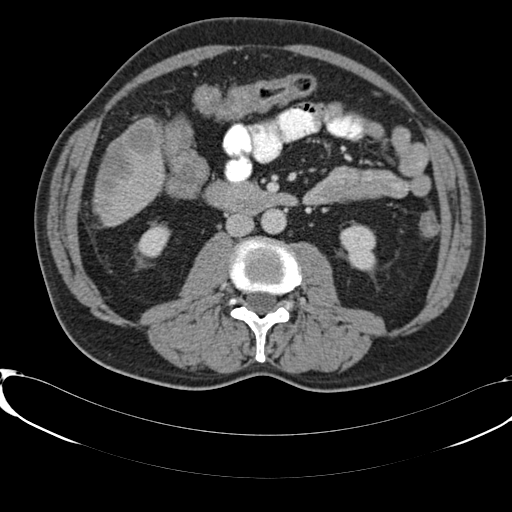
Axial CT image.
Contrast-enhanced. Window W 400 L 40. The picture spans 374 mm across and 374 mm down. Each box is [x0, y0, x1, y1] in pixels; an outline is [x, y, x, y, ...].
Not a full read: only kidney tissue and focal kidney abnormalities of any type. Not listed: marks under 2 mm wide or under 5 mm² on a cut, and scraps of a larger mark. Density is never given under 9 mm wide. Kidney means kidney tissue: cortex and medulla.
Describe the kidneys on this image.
The right renal parenchyma is at [136, 224, 172, 268], at the level of its lower third. The left renal parenchyma is at [338, 223, 378, 274], at the level of its lower third.
No abnormality is recorded in either kidney on this cut.